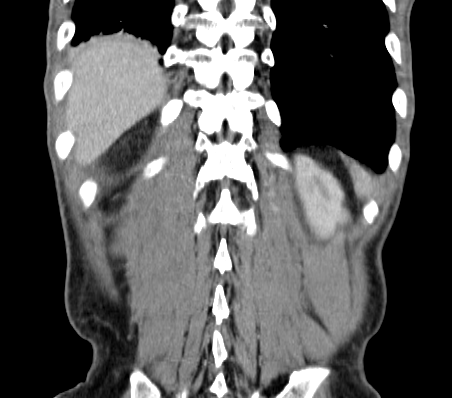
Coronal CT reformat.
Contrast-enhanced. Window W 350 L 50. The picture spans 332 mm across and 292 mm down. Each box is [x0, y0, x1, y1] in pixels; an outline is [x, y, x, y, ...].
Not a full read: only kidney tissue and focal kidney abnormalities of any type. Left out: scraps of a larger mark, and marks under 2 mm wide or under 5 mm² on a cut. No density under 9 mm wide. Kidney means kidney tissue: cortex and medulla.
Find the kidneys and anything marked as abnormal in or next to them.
No right kidney on this image. Left kidney tissue: [293, 153, 351, 245].
The left kidney shows no marked focal abnormality here.